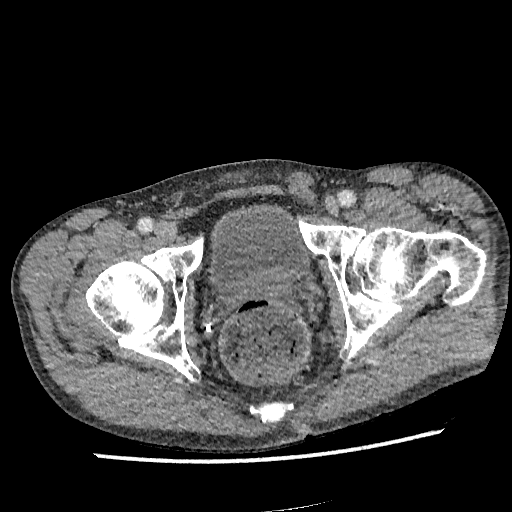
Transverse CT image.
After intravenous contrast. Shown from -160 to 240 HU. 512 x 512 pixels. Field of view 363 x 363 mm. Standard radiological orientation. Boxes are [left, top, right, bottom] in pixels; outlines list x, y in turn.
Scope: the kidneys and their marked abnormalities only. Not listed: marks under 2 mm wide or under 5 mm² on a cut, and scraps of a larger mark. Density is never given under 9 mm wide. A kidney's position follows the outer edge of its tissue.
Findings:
This slice is about 15 cm below the level of the kidneys and shows no kidney.